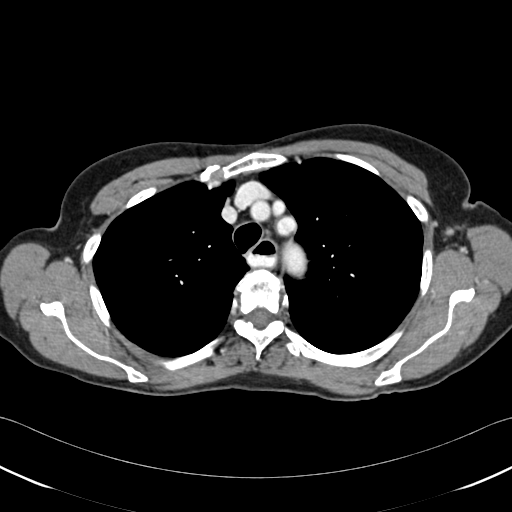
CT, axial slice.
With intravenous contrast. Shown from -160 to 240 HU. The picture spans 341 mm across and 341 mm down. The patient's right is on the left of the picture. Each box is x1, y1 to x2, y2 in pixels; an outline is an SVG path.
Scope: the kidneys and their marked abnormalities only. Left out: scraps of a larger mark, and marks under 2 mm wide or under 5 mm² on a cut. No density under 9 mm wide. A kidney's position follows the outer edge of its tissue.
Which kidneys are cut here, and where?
The slice lies above the level of the kidneys, by about 18 cm; no kidney tissue is cut.
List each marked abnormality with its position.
None.